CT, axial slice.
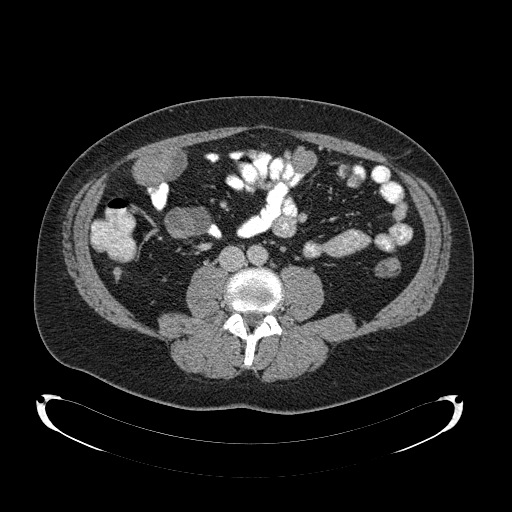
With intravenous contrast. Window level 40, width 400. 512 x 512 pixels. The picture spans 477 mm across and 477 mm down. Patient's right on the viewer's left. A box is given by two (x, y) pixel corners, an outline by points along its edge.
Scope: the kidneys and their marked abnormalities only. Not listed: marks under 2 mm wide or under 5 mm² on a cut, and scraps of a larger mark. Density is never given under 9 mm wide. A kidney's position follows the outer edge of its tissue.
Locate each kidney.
No kidney is on this slice, which lies less than 3 cm below the level of the kidneys.
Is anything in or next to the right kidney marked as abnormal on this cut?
No.
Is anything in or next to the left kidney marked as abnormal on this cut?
No.